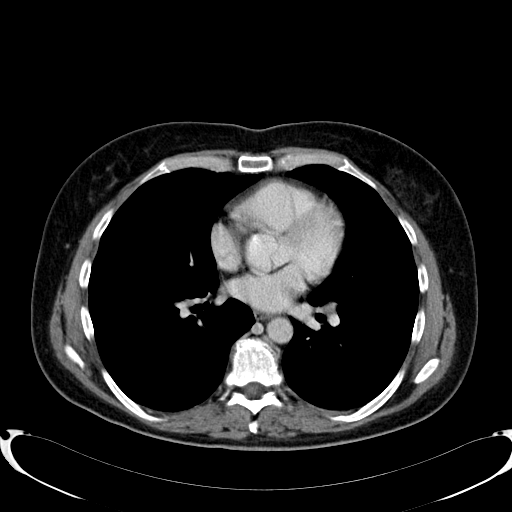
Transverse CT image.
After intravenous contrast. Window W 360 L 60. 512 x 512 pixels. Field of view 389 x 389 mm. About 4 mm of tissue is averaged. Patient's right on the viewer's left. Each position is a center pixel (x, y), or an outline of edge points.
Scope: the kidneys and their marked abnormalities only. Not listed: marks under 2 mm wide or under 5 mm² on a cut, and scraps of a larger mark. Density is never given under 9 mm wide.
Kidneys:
No kidney is on this slice, which lies about 10 cm above the level of the kidneys.